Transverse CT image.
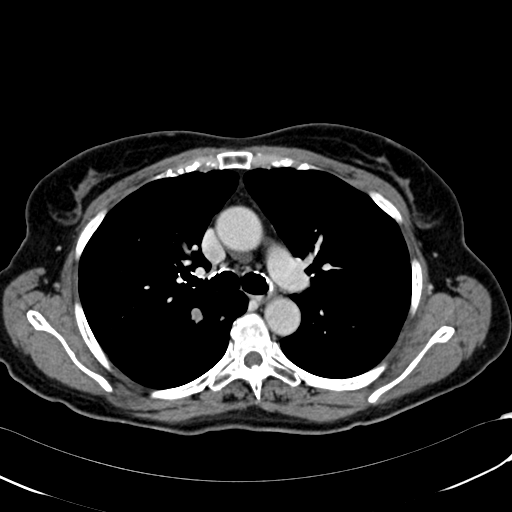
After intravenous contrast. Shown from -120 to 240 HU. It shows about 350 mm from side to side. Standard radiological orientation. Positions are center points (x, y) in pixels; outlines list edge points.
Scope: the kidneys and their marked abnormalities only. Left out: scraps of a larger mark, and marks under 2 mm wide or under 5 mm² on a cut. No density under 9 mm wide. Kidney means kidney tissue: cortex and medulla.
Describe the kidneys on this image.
The slice lies above the level of the kidneys, by roughly 18 cm; no kidney tissue is cut.